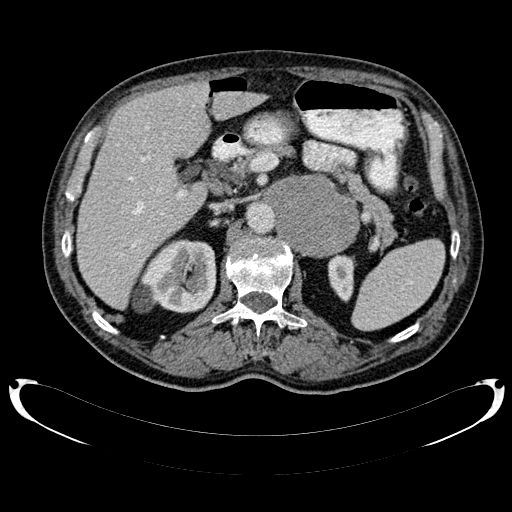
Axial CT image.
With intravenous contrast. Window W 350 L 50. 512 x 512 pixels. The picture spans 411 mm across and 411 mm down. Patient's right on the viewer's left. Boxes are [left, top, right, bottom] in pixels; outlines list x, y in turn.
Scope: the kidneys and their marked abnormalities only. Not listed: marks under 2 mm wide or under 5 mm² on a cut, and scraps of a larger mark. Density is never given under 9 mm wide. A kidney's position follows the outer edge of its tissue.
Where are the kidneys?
Right kidney tissue: outline [175, 242, 205, 243, 209, 245, 208, 246, 212, 249, 215, 256, 216, 277, 212, 295, 203, 307, 196, 311, 188, 313, 178, 313, 170, 309, 166, 309, 160, 304, 156, 303, 153, 299, 153, 293, 151, 288, 146, 284, 140, 284, 148, 264, 153, 261, 165, 247]. Left kidney tissue: outline [338, 255, 347, 255, 351, 258, 353, 262, 354, 291, 349, 302, 345, 302, 338, 296, 337, 293, 332, 288, 329, 281, 328, 263, 331, 258]; the slice crosses its upper pole.
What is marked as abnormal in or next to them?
25 by 19 mm focal abnormality of the right kidney, posterolateral part, at [131, 283, 157, 315]; about 5 HU inside, near water density, hypodense to the adjacent parenchyma (130 HU).
No focal abnormality is recorded in the left kidney on this cut.